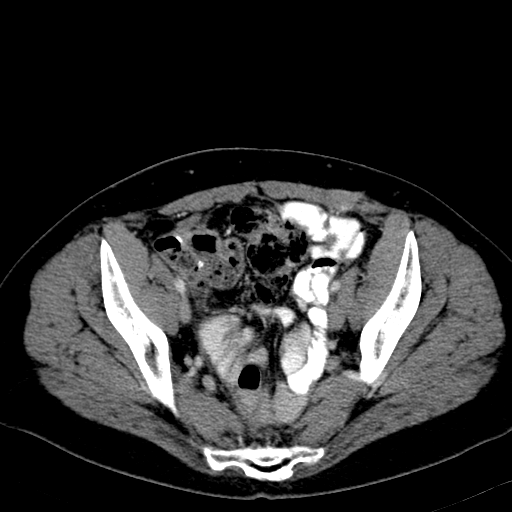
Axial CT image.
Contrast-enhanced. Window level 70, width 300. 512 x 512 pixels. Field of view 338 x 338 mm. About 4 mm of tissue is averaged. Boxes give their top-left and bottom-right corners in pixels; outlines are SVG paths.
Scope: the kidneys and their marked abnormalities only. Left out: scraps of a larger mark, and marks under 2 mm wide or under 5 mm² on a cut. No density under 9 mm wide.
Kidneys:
The slice lies below the level of the kidneys, by roughly 10 cm; no kidney tissue is cut.